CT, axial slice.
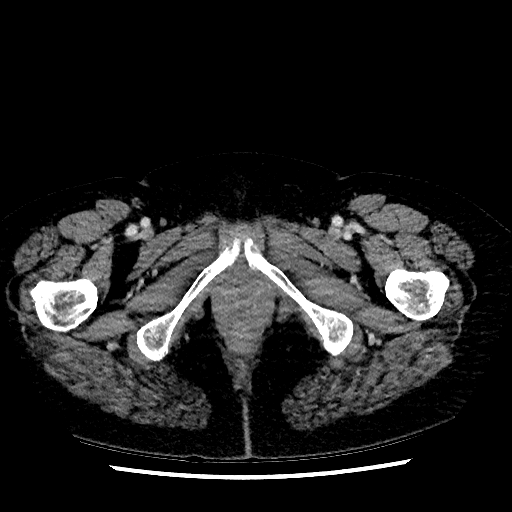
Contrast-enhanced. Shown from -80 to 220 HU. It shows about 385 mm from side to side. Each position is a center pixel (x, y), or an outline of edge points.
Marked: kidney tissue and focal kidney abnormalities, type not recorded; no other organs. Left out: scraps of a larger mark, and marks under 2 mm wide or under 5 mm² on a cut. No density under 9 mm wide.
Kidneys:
This slice is roughly 23 cm below the level of the kidneys and shows no kidney.